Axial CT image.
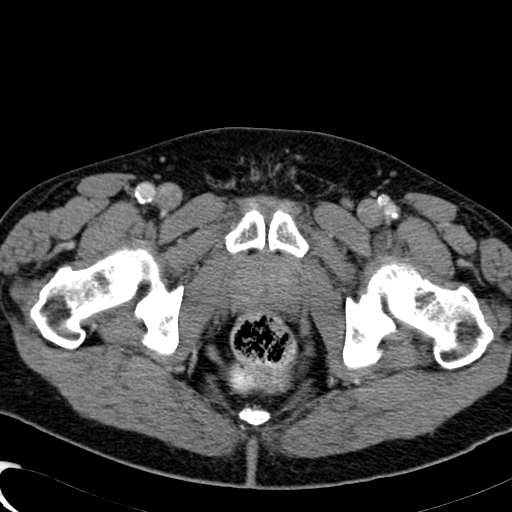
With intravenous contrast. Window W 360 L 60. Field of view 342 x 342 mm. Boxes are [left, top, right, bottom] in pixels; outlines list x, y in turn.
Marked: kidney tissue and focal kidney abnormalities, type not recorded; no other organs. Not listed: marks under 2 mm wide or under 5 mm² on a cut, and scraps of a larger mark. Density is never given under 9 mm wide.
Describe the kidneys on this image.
The slice lies below the level of the kidneys, by about 17 cm; no kidney tissue is cut.